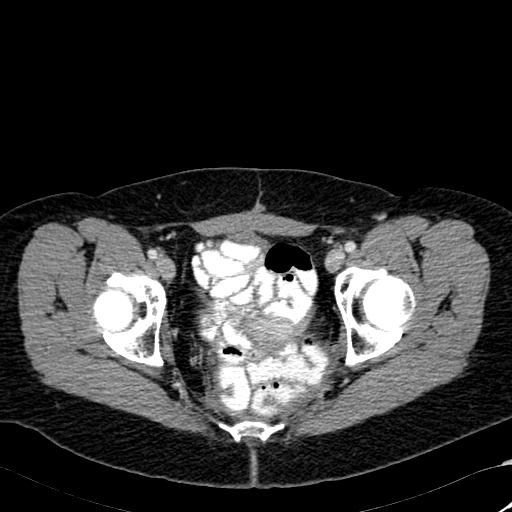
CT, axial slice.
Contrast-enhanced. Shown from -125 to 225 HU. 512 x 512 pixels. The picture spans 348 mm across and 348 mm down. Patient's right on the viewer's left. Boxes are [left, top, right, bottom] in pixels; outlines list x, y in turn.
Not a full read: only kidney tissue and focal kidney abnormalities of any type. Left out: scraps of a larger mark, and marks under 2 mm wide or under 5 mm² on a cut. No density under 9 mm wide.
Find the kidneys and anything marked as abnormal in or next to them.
No kidney is on this slice, which lies roughly 12 cm below the level of the kidneys.